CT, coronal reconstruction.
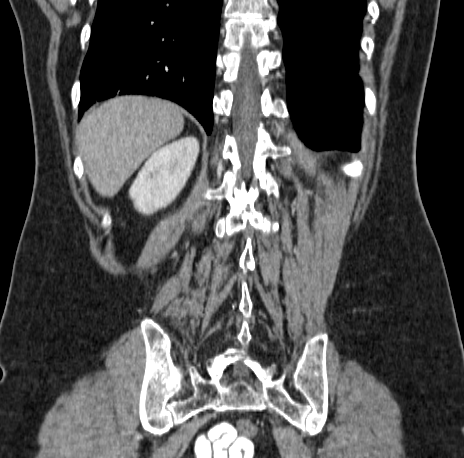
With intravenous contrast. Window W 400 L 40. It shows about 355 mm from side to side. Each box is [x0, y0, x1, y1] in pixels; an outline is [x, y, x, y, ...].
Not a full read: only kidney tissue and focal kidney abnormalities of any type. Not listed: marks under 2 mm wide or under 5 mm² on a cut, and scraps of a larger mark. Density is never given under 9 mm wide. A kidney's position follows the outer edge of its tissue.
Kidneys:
Right kidney tissue: outline [184, 137, 195, 137, 198, 141, 197, 159, 193, 166, 191, 174, 188, 177, 187, 182, 179, 194, 169, 204, 158, 210, 143, 212, 137, 206, 131, 196, 131, 188, 134, 181, 137, 179, 137, 176, 146, 163, 154, 155, 154, 153, 161, 149, 164, 149, 167, 145, 171, 145, 172, 143, 175, 143, 177, 141, 181, 141]. The left kidney is not seen on this cut.
No abnormality is recorded in the right kidney on this cut.